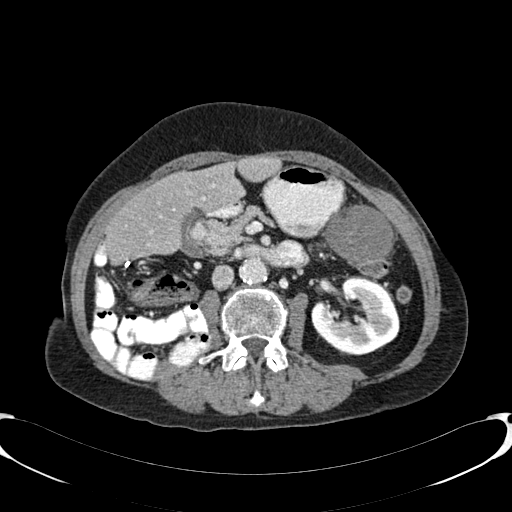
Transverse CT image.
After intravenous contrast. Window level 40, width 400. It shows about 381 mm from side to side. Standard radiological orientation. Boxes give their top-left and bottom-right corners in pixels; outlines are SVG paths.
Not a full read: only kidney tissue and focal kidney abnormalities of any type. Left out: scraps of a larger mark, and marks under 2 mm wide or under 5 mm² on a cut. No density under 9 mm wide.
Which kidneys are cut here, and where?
There is no right kidney. Left kidney x1=310 y1=276 x2=402 y2=357, at the level of its middle third.
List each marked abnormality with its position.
The left kidney shows no marked abnormality here.